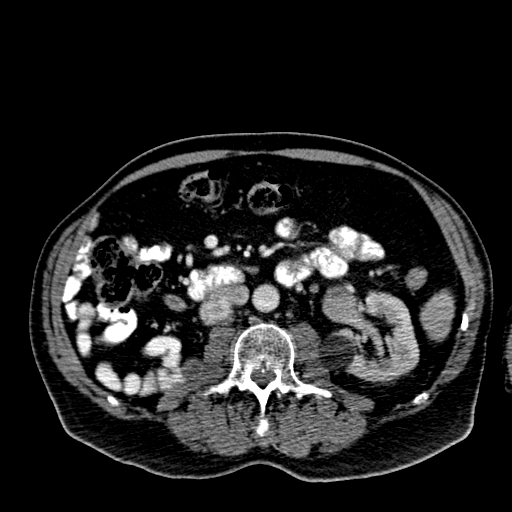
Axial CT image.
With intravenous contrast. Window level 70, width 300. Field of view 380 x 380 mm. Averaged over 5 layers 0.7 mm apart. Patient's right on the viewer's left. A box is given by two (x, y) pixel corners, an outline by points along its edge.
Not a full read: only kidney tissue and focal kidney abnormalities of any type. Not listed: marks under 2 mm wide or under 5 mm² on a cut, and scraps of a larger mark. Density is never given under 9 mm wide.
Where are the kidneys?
Right kidney tissue: outline (214, 298) (228, 300) (232, 304) (232, 320) (226, 324) (220, 324) (219, 325) (208, 324) (202, 318) (201, 315) (202, 306) (206, 301); the outlined structure lies near the midline and may not be kidney. Left kidney tissue: outline (372, 291) (385, 292) (386, 294) (391, 294) (396, 296) (398, 299) (402, 300) (408, 310) (410, 311) (416, 341) (418, 342) (419, 346) (419, 362) (416, 368) (413, 369) (411, 372) (407, 373) (406, 375) (389, 381) (366, 381) (352, 375) (347, 371) (344, 371) (351, 362) (354, 356) (355, 349) (353, 343) (347, 337) (337, 333) (341, 330) (351, 330) (355, 335) (360, 335) (360, 338) (358, 339) (358, 348) (362, 356) (367, 360) (378, 361) (380, 358) (387, 358) (391, 355) (389, 352) (391, 350) (393, 326) (389, 323) (388, 319) (387, 322) (387, 320) (384, 317) (369, 314) (368, 307) (366, 306) (367, 304) (365, 303) (365, 298) (366, 295), at the level of its mid portion.
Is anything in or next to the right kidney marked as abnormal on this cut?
No. The right kidney shows no marked lesion here.
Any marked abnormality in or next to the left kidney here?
Yes. 29 x 28 mm lesion of the left kidney, medial part, at (316, 333)-(356, 372); mean about -20 HU, hypodense to the adjacent parenchyma (95 HU).